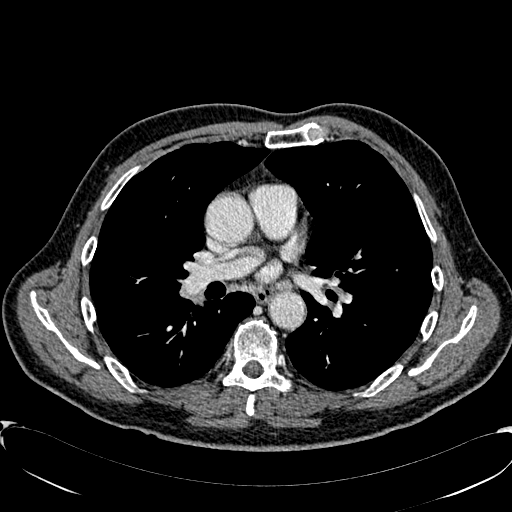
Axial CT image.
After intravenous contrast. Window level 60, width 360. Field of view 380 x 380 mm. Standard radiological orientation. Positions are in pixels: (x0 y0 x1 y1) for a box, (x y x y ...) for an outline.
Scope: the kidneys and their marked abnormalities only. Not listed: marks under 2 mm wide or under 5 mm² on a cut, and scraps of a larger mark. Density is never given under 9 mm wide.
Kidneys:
The slice lies above the level of the kidney, by roughly 13 cm; no kidney tissue is cut.